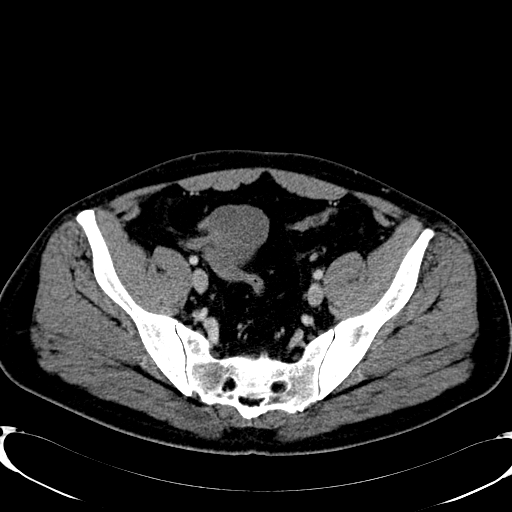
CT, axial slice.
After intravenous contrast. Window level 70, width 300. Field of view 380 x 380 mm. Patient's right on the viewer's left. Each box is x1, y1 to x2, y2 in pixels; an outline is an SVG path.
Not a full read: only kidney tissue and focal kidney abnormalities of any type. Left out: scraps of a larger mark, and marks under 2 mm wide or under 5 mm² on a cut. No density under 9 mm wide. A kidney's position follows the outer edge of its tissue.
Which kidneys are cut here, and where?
The slice lies below the level of the kidneys, by roughly 15 cm; no kidney tissue is cut.
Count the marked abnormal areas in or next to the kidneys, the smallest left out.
None.